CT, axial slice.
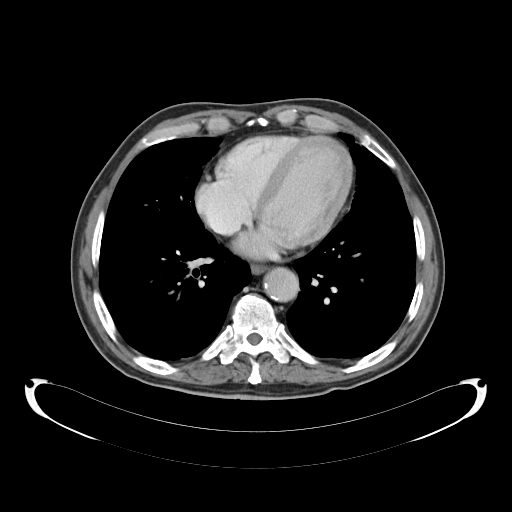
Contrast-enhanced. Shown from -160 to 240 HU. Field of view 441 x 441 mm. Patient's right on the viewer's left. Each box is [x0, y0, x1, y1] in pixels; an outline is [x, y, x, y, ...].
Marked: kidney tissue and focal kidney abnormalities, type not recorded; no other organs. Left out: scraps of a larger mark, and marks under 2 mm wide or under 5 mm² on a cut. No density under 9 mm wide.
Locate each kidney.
No kidney is on this slice, which lies roughly 8 cm above the level of the kidneys.
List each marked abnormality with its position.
None.